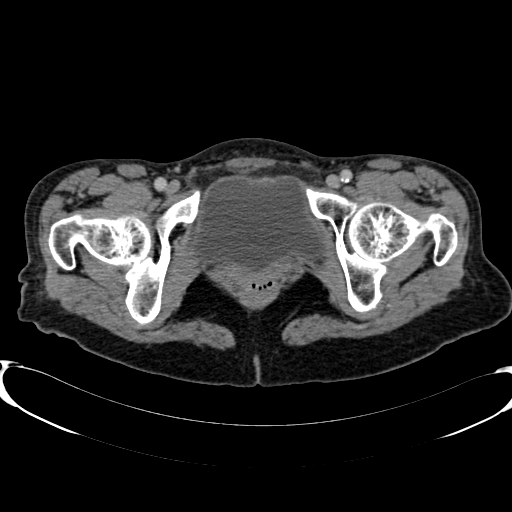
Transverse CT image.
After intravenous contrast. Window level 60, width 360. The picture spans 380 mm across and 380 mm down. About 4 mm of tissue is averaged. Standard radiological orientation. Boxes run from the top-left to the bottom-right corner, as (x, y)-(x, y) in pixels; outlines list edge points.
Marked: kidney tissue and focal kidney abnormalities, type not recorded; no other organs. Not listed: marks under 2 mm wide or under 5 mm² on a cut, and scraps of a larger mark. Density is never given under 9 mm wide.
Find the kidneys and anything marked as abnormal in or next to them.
No kidney is on this slice, which lies about 16 cm below the level of the kidneys.